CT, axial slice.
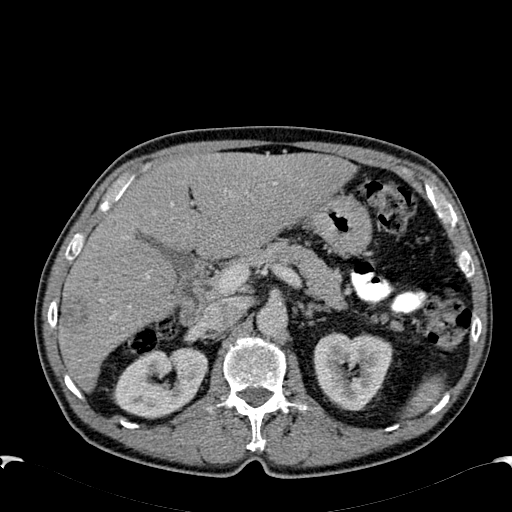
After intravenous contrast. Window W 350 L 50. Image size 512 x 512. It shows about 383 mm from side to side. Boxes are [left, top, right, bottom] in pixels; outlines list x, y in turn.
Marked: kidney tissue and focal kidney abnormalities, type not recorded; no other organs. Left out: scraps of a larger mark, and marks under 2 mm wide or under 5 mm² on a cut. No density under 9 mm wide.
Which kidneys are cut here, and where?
Right kidney tissue: [114, 347, 210, 420]; the slice crosses its middle third. The left renal parenchyma is at [311, 332, 394, 412]; the slice crosses its upper third.
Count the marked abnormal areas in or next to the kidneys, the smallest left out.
None.
No focal abnormality is marked in either kidney on this image.